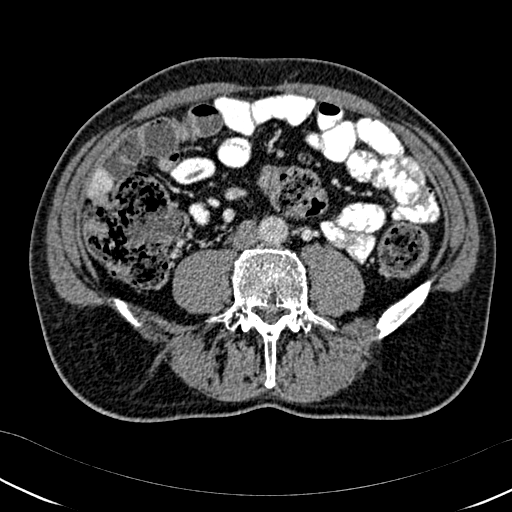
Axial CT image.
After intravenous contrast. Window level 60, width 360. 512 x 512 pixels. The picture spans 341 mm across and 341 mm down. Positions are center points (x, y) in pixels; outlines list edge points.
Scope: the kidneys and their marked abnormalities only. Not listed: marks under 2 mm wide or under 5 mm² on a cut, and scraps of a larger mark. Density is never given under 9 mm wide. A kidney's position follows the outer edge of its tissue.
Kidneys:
The slice lies below the level of the kidneys, by less than 3 cm; no kidney tissue is cut.